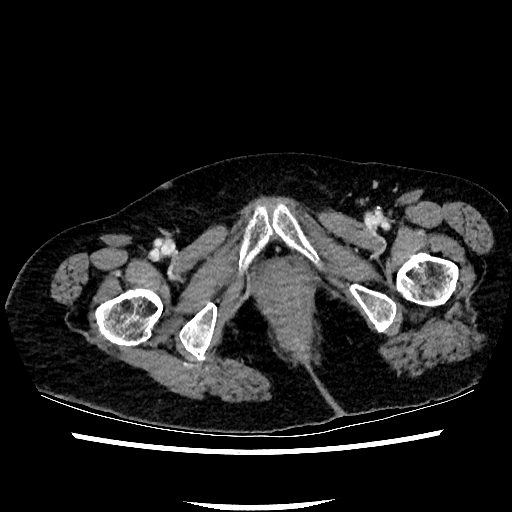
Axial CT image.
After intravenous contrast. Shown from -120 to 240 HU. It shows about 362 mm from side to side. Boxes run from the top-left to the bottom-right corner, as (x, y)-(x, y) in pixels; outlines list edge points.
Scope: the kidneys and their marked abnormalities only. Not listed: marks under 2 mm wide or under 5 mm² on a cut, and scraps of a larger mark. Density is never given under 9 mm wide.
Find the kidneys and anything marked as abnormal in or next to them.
The slice lies below the level of the kidneys, by roughly 19 cm; no kidney tissue is cut.